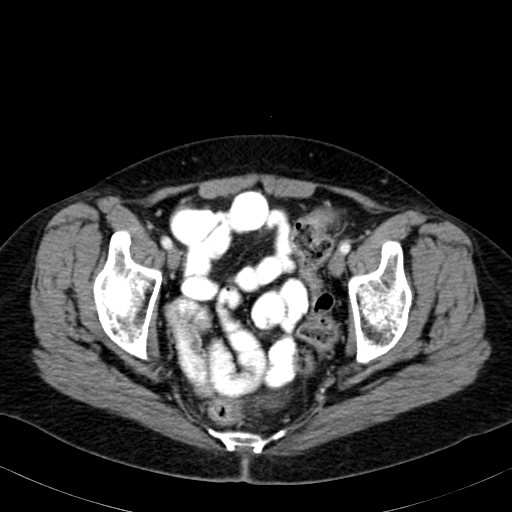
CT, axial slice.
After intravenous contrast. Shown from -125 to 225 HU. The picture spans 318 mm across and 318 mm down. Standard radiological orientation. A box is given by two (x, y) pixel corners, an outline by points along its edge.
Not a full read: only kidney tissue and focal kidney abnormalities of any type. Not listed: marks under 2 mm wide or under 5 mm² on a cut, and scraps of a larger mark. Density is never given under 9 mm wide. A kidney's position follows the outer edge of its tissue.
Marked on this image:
This slice is roughly 16 cm below the level of the kidneys and shows no kidney.